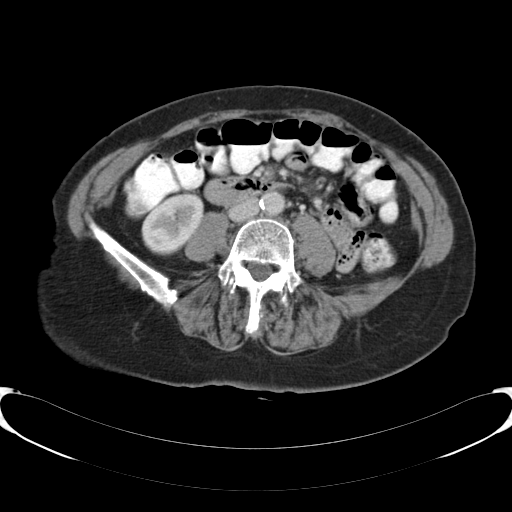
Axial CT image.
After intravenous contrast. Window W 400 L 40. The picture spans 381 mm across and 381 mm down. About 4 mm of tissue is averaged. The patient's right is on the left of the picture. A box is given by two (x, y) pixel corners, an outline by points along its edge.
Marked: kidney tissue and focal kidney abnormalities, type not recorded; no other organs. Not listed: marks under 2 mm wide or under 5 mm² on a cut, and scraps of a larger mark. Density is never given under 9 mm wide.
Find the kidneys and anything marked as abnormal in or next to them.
Right kidney tissue: (141, 193)-(204, 256), cut through its lower third. No left kidney on this image.
No abnormality is recorded in the right kidney on this cut.